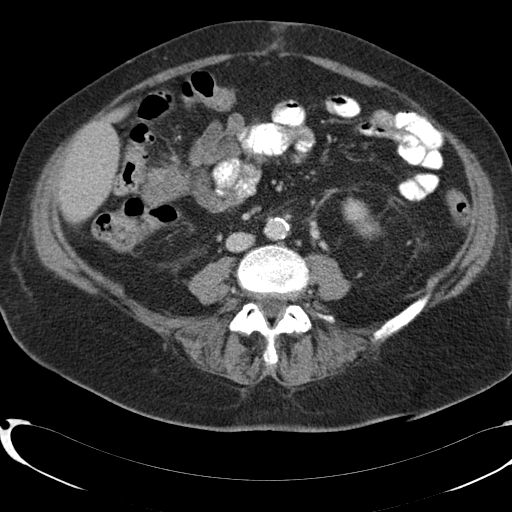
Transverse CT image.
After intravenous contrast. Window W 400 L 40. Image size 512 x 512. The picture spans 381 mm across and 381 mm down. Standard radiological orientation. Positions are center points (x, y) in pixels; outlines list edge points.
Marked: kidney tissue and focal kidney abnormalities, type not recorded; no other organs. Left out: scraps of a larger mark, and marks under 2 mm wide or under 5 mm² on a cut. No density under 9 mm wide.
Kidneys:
The right kidney is not seen on this cut. Left kidney tissue: outline (349, 198) (360, 200) (361, 202) (366, 204) (368, 210) (370, 211) (371, 218) (375, 222) (379, 223) (380, 227) (382, 228) (382, 232) (380, 233) (378, 237) (375, 238) (361, 237) (359, 233) (357, 232) (356, 228) (345, 219) (343, 206) (344, 203).
The left kidney shows no marked abnormality here.